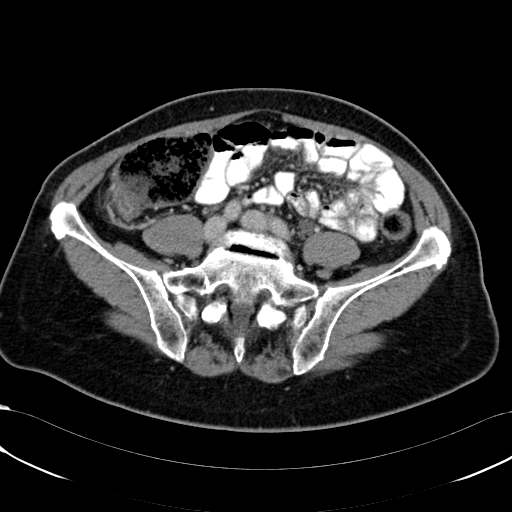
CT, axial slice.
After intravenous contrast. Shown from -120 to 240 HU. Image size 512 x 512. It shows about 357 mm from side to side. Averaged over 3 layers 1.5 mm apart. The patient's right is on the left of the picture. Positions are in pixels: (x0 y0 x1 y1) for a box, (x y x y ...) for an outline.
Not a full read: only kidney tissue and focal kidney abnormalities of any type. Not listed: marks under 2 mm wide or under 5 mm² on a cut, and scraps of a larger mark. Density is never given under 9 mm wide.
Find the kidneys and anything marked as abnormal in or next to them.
No kidney is on this slice, which lies less than 3 cm below the level of the kidneys.